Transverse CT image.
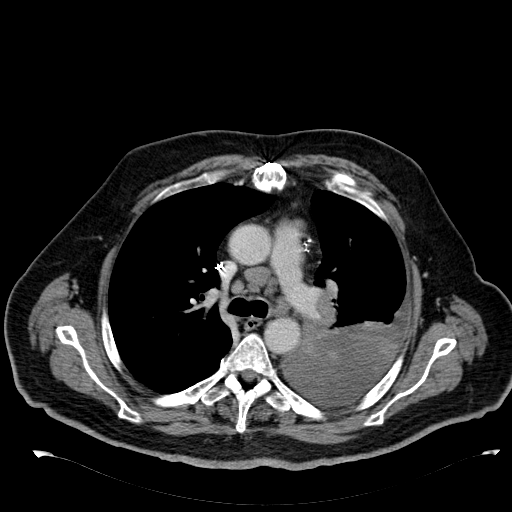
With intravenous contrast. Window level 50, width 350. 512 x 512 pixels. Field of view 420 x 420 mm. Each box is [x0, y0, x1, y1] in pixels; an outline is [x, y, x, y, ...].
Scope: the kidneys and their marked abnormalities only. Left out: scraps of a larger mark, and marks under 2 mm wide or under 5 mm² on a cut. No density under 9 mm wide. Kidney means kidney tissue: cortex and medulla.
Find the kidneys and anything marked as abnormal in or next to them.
This slice is roughly 18 cm above the level of the kidneys and shows no kidney.